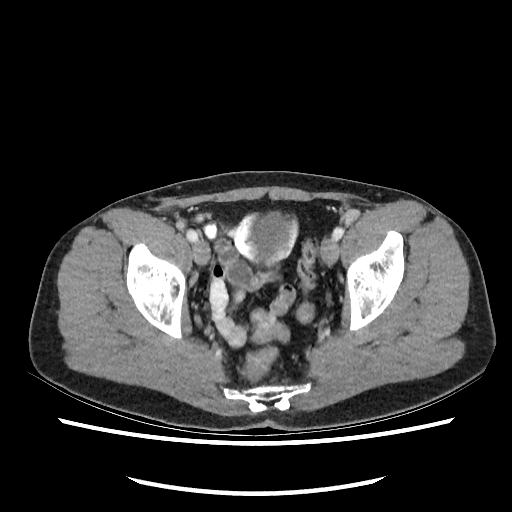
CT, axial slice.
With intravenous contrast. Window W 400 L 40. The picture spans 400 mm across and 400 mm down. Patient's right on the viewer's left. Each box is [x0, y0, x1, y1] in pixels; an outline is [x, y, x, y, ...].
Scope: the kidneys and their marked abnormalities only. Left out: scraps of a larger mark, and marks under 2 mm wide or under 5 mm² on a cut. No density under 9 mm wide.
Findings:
The slice lies below the level of the kidneys, by about 15 cm; no kidney tissue is cut.